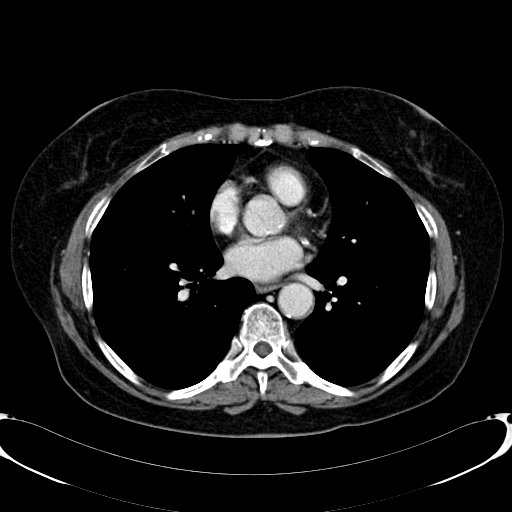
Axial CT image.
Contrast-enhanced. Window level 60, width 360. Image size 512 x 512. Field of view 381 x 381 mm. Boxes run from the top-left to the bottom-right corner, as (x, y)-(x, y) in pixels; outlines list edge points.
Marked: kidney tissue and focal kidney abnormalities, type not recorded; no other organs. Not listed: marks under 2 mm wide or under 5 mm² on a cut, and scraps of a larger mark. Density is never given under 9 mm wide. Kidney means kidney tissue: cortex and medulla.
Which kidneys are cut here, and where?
This slice is about 10 cm above the level of the kidney and shows no kidney.
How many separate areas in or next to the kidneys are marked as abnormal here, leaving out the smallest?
None.